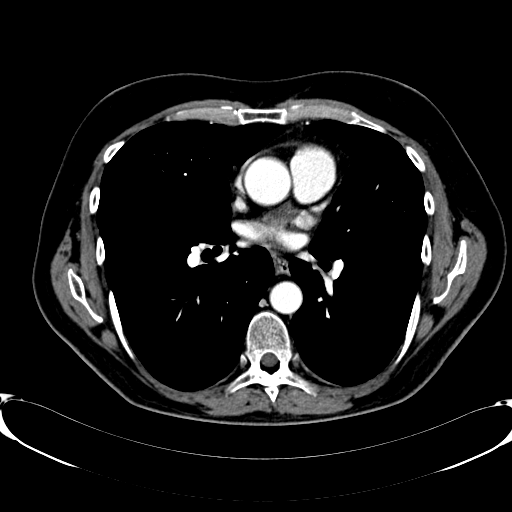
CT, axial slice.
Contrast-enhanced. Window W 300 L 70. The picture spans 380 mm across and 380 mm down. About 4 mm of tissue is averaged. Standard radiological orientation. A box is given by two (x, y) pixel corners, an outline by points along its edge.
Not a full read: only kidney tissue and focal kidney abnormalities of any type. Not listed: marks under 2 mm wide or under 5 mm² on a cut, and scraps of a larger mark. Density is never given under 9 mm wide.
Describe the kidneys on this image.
The slice lies above the level of the kidneys, by about 17 cm; no kidney tissue is cut.